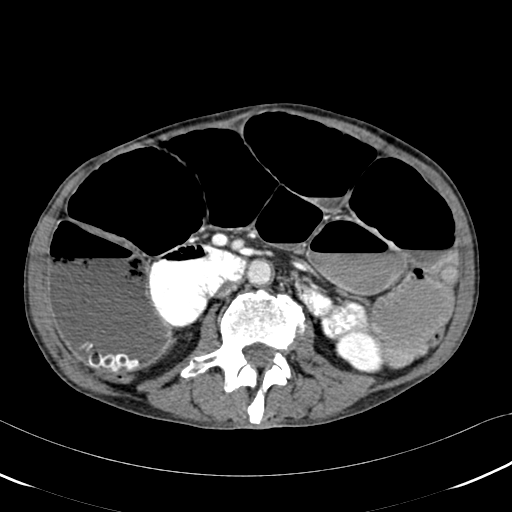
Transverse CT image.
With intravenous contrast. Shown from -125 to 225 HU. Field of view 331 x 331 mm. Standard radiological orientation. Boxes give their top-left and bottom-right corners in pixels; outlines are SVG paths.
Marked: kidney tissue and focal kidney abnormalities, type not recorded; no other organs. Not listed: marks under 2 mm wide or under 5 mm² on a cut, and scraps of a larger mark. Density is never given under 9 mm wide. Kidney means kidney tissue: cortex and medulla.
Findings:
This cut lies at the very end of the right kidney. The left renal parenchyma is at x1=337 y1=332 x2=381 y2=374, cut through its lower pole.
The left kidney shows no marked lesion here.